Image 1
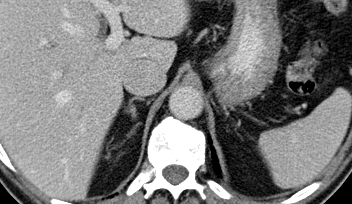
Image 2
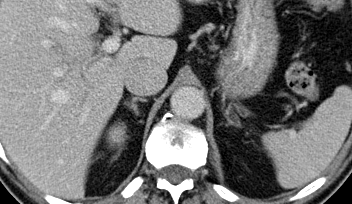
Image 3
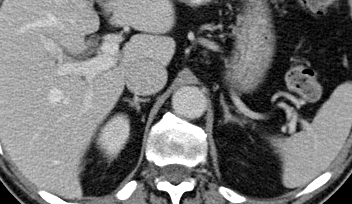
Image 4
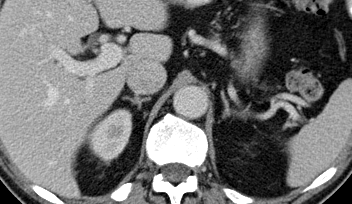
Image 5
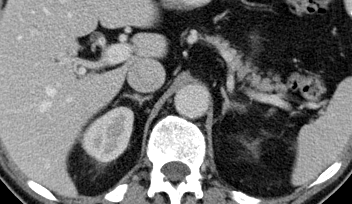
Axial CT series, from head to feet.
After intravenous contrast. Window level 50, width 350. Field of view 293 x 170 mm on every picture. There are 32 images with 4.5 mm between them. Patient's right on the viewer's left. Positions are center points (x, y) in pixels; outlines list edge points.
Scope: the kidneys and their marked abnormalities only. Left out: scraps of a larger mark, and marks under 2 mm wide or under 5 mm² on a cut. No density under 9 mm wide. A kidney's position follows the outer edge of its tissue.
Right kidney: first seen on image 2. On image 2, right kidney center (116, 134). Images 1 to 5: no abnormality recorded.
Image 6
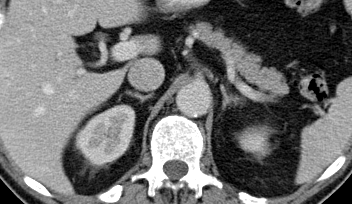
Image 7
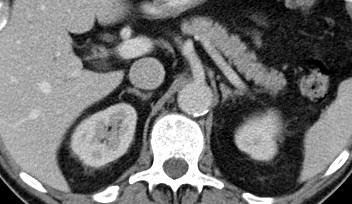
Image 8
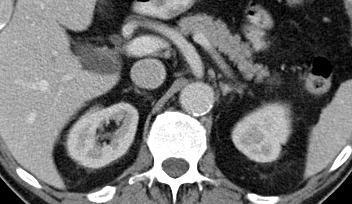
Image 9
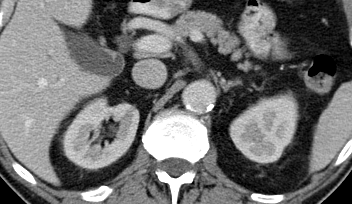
The left kidney comes into view on image 6. Image 9: right kidney center (101, 132) and left kidney center (264, 129). Images 6 to 9: no abnormality recorded.
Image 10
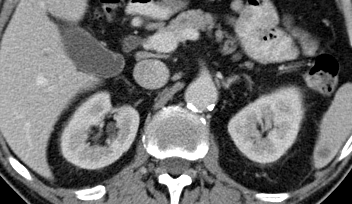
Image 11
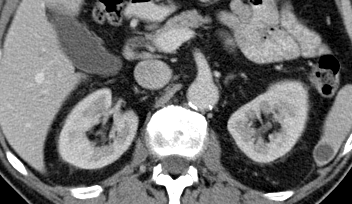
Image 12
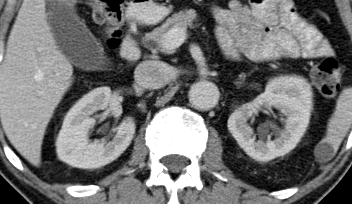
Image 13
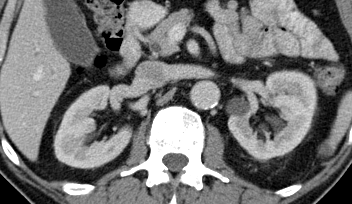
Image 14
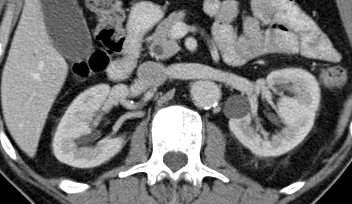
Image 10: right kidney center (100, 131) and left kidney center (265, 126). 5 x 3 mm abnormality of the left kidney, on image 11 at center (305, 86). A further abnormality on the left goes on past image 14.
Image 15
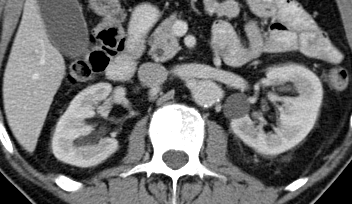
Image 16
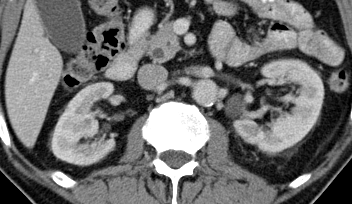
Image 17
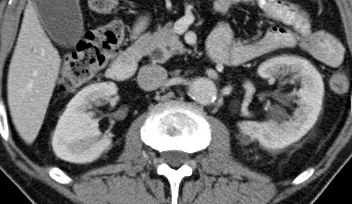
On image 16, right kidney center (83, 123) and left kidney outline (285, 60) (298, 60) (310, 66) (317, 73) (321, 83) (323, 84) (324, 97) (318, 116) (310, 131) (301, 140) (285, 150) (278, 152) (268, 152) (258, 148) (254, 144) (246, 140) (238, 132) (235, 120) (239, 119) (243, 115) (258, 125) (266, 129) (269, 129) (273, 125) (274, 118) (276, 119) (281, 114) (288, 113) (293, 108) (296, 104) (299, 92) (298, 83) (290, 76) (269, 79) (266, 78) (262, 71) (267, 65) (273, 62). 25 x 22 mm abnormality of the left kidney, seen from image 12 to 17; on image 15 it is at center (236, 106); about 15 HU inside, near water density. A further abnormality on the left goes on past image 17.
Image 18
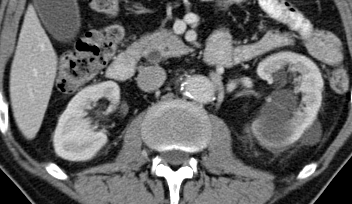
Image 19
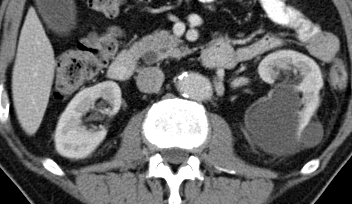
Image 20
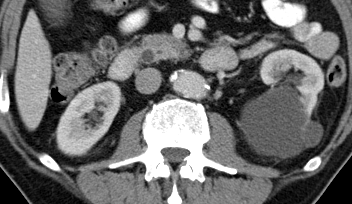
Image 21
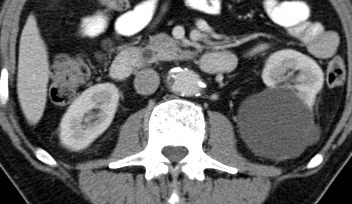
On image 19, right kidney center (88, 120) and left kidney outline (278, 50) (290, 50) (302, 53) (313, 59) (321, 69) (323, 74) (323, 87) (319, 93) (320, 100) (316, 112) (311, 121) (304, 127) (300, 132) (300, 104) (298, 100) (299, 93) (296, 91) (296, 88) (300, 87) (303, 84) (303, 78) (301, 73) (295, 67) (288, 67) (281, 70) (274, 76) (275, 81) (273, 84) (267, 84) (262, 79) (258, 71) (260, 62) (269, 54). The left kidney shows an abnormality that goes on past image 21.
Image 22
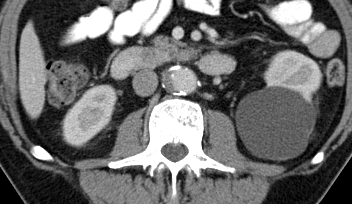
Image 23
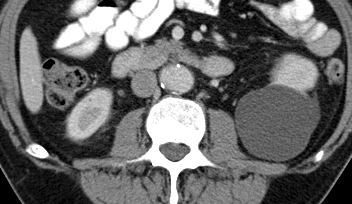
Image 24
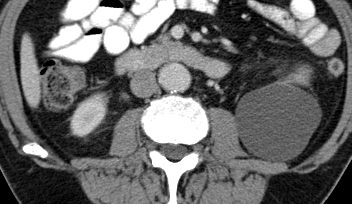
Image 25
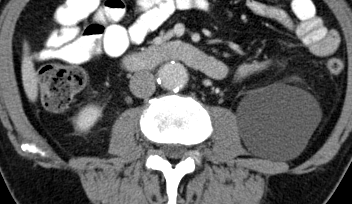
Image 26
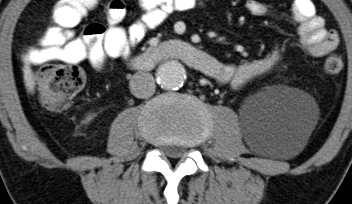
On image 23, right kidney center (89, 115) and left kidney outline (285, 55) (295, 55) (303, 57) (311, 61) (318, 69) (318, 78) (316, 84) (306, 91) (306, 94) (288, 86) (278, 84) (266, 86) (270, 81) (280, 59). An abnormality on the left continues beyond image 26. The left kidney ends on image 24. Right kidney: last seen on image 25.
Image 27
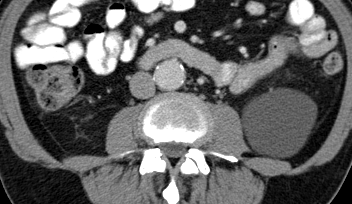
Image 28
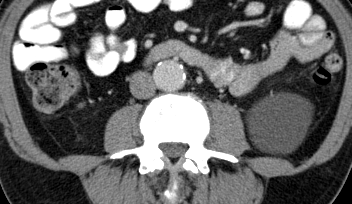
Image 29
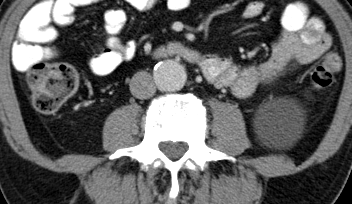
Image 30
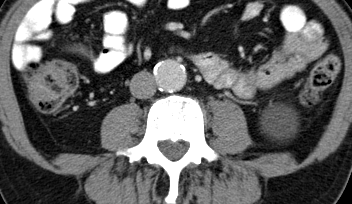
The left kidney shows an abnormality that goes on past image 30.
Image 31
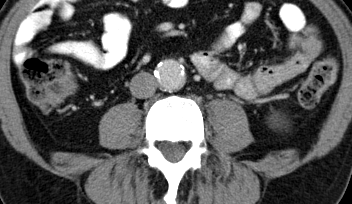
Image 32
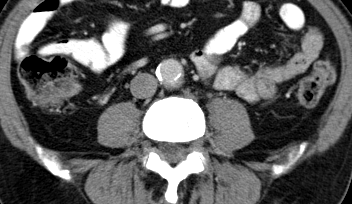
The left kidney has an abnormality of 73 x 65 mm, seen from image 17 to 31; on image 24 it is at outline (277, 83) (295, 87) (314, 96) (322, 109) (320, 122) (311, 136) (307, 147) (298, 156) (287, 161) (265, 160) (252, 155) (243, 145) (239, 138) (235, 120) (235, 110) (237, 104) (247, 92) (251, 90) (258, 90) (267, 85); mean about 5 HU, close to water in density.
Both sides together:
Right kidney: about 11.5 cm long, about 180 mL of kidney tissue.
Left kidney: about 160 mL of kidney tissue, three marked abnormalities seen on these images.